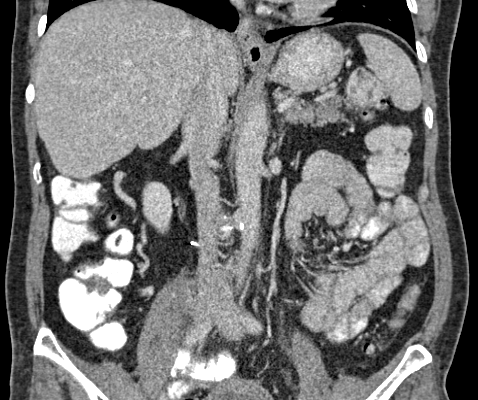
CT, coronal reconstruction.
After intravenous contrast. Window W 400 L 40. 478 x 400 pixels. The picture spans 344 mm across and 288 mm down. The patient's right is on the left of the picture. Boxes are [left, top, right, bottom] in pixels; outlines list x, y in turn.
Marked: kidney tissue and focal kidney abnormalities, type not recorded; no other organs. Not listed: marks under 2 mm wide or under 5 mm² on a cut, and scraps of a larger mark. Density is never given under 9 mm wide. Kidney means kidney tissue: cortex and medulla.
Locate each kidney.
Right kidney tissue: outline [153, 182, 160, 182, 164, 185, 169, 190, 171, 195, 171, 207, 173, 214, 171, 217, 169, 227, 166, 231, 157, 231, 152, 227, 141, 207, 141, 203, 144, 199, 143, 189, 145, 186]. The left kidney is not seen on this cut.
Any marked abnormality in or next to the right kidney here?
No. No focal abnormality is marked in the right kidney on this image.
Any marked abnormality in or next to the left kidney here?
No.